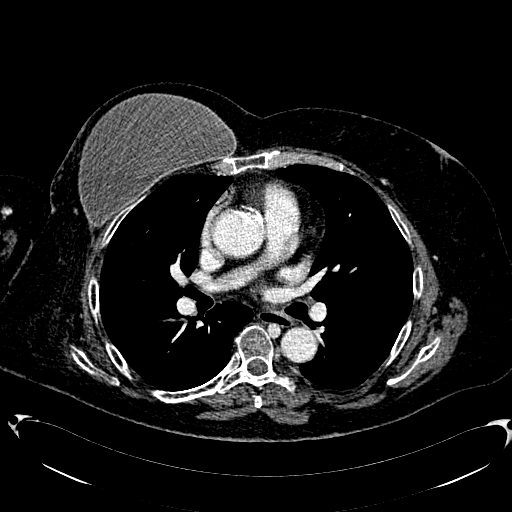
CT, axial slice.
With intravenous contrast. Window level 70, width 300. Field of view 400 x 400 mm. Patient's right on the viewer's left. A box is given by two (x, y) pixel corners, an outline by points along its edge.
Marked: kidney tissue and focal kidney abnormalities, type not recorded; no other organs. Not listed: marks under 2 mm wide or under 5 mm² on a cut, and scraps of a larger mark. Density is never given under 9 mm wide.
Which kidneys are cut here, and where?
The slice lies above the level of the kidneys, by roughly 14 cm; no kidney tissue is cut.
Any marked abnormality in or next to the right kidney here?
No.
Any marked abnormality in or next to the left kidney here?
No.